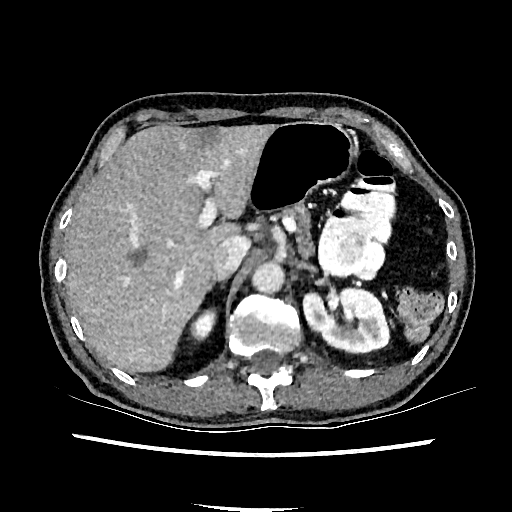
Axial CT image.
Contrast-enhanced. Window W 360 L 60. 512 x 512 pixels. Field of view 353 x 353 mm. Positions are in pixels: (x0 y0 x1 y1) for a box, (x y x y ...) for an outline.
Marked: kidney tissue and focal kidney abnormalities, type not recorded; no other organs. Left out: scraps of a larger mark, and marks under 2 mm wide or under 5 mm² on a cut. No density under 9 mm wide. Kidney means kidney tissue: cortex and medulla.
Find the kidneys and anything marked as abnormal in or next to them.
Right kidney tissue: (188 310 217 341); the slice crosses its upper pole. Left kidney (301 285 391 355), cut through its interpolar region.
No abnormality is recorded in either kidney on this cut.